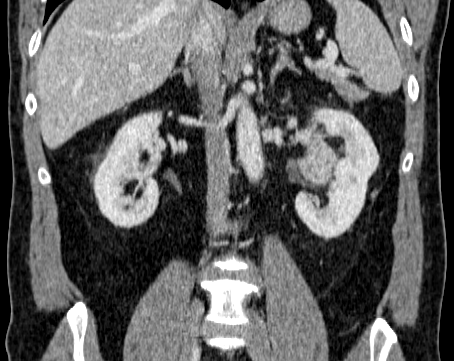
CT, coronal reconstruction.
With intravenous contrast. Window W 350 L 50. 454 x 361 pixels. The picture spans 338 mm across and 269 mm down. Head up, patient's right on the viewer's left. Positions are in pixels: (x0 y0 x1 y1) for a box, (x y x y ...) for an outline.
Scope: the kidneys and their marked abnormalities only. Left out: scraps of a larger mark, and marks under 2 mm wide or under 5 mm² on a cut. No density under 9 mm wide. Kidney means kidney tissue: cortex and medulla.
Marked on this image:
Right kidney (92 111 162 230). Left kidney tissue: in two parts, outline (321 109 331 109 333 111 338 111 340 113 348 113 360 121 376 145 380 163 377 166 373 177 368 183 364 206 360 214 345 232 332 240 324 240 313 232 303 222 295 208 295 202 298 194 307 194 314 198 321 208 324 208 326 206 329 198 329 192 334 190 332 177 336 158 335 153 344 153 346 150 345 140 340 135 342 134 341 133 328 133 316 127 314 119 316 113) and (303 133 330 146).
Lesion of the left kidney, medial part, 35 mm, outline (314 139 322 139 327 145 331 147 336 155 333 177 324 186 318 186 314 182 308 180 300 172 298 165 299 158 306 152 306 148 303 143 308 143); average density 110 HU.
11 mm lesion of the left kidney, at (300 126 317 133).
The right kidney shows no marked lesion here.